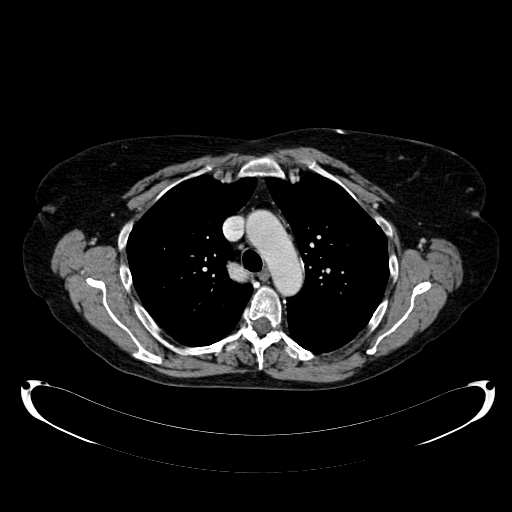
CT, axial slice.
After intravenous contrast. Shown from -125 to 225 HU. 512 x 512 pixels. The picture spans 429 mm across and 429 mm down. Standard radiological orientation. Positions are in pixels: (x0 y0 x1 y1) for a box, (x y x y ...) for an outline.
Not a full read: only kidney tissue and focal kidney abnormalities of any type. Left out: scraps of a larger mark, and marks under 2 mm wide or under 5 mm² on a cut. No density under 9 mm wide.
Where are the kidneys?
No kidney is on this slice, which lies roughly 18 cm above the level of the kidney.
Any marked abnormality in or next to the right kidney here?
No.
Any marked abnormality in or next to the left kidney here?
No.